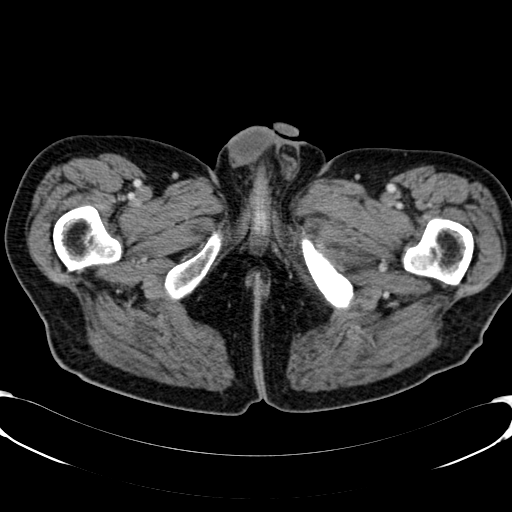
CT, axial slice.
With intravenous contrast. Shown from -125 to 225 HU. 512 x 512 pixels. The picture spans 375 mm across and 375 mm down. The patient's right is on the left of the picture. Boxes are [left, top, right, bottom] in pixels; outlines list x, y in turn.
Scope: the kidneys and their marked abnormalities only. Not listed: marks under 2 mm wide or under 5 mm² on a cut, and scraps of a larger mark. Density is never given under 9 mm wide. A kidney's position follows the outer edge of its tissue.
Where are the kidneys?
The slice lies below the level of the kidneys, by about 24 cm; no kidney tissue is cut.
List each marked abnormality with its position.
None.